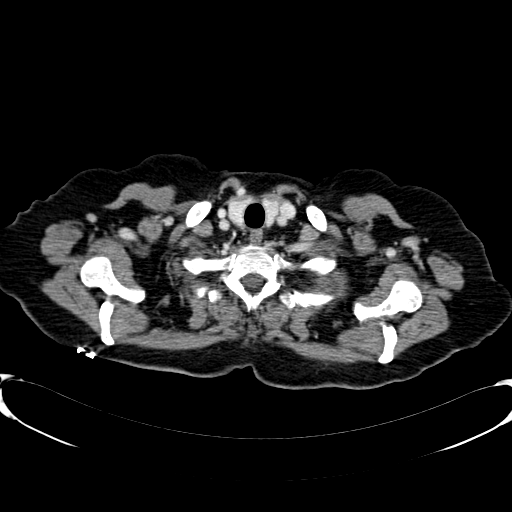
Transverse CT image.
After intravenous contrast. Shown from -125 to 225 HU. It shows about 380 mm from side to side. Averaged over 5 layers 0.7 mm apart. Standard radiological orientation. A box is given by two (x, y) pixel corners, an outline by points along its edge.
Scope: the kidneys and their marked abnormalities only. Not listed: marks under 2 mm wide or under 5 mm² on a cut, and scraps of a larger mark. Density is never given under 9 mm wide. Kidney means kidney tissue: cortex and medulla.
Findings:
No kidney is on this slice, which lies about 29 cm above the level of the kidney.